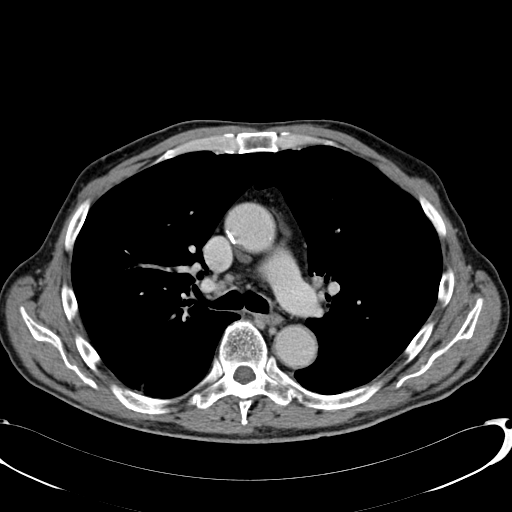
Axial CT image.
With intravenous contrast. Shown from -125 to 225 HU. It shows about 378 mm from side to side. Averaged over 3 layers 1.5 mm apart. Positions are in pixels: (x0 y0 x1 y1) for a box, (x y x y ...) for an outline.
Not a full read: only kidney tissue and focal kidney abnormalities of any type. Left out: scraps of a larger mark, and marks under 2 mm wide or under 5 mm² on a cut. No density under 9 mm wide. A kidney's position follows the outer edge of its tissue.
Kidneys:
The slice lies above the level of the kidneys, by roughly 19 cm; no kidney tissue is cut.